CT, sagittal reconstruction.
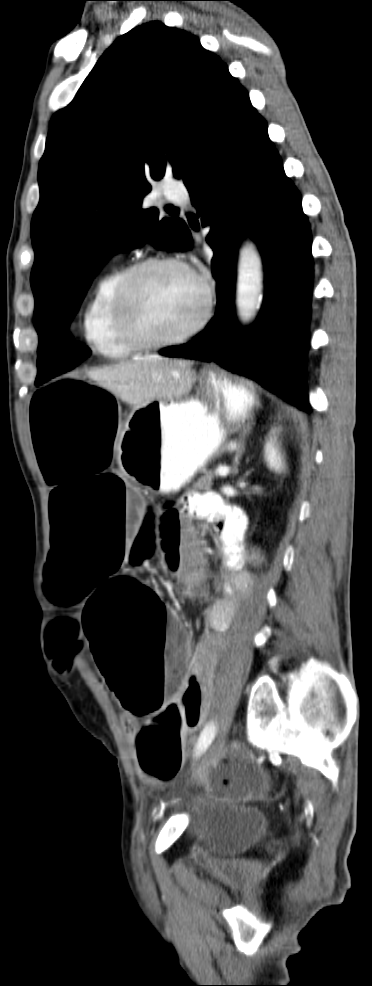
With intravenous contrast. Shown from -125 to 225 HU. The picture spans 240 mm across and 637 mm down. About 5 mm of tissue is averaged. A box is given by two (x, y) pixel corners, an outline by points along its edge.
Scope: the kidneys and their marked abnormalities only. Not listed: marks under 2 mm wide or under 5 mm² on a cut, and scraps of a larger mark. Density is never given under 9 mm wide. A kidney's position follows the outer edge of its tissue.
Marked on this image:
Left kidney tissue: outline (272, 440) (278, 443) (281, 453) (284, 458) (285, 470) (283, 472) (274, 471) (268, 464) (267, 452) (265, 448) (269, 442).
No focal abnormality is marked in the left kidney on this image.